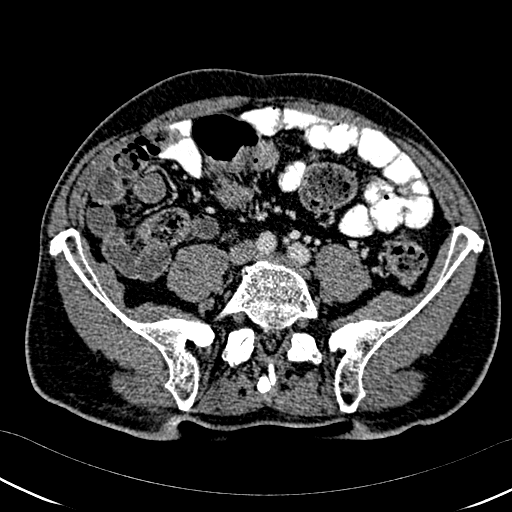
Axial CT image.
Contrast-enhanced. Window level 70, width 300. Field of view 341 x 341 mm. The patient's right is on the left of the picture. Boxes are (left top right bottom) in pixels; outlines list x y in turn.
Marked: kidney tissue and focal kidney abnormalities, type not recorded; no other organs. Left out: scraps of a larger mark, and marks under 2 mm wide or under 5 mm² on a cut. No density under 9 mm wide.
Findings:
No kidney is on this slice, which lies about 6 cm below the level of the kidneys.